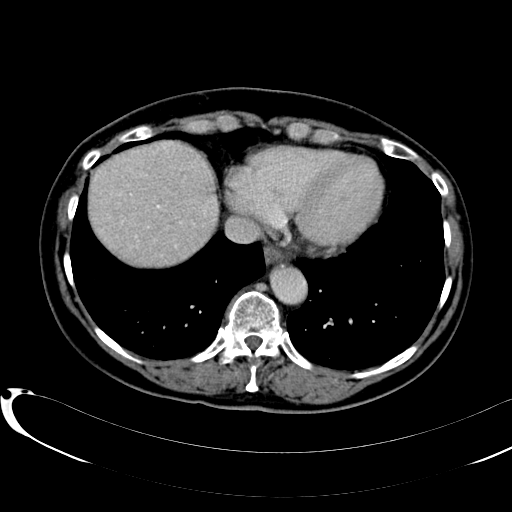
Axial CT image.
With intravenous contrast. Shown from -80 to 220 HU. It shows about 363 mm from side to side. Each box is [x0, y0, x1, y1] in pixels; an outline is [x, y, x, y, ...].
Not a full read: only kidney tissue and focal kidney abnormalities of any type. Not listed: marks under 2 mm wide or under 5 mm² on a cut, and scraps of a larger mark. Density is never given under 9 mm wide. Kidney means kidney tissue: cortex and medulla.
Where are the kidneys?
This slice is roughly 6 cm above the level of the kidneys and shows no kidney.
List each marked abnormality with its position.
None.